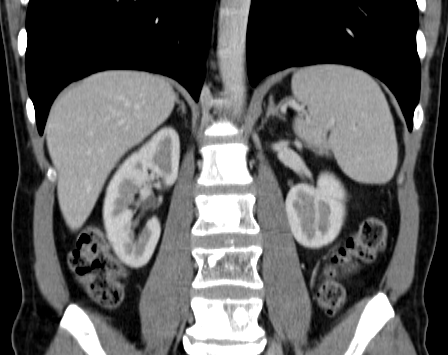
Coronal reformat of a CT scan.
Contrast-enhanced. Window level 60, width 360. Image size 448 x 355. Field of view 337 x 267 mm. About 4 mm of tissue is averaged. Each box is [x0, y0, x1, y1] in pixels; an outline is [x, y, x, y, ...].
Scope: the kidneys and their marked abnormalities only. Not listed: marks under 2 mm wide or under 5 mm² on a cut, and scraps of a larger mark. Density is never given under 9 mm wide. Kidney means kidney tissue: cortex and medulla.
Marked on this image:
Right kidney [101, 125, 182, 271]. The left renal parenchyma is at [284, 171, 348, 251].
No abnormality is recorded in either kidney on this cut.